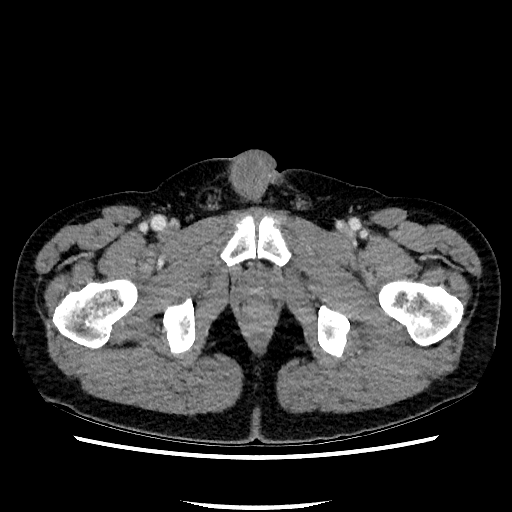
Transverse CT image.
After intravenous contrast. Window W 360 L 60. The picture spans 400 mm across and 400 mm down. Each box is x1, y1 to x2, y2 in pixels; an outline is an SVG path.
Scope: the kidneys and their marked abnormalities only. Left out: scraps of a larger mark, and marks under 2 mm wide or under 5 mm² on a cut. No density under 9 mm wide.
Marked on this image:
This slice is roughly 22 cm below the level of the kidneys and shows no kidney.